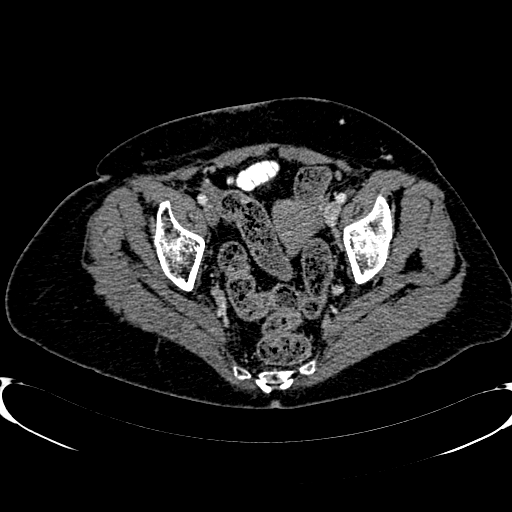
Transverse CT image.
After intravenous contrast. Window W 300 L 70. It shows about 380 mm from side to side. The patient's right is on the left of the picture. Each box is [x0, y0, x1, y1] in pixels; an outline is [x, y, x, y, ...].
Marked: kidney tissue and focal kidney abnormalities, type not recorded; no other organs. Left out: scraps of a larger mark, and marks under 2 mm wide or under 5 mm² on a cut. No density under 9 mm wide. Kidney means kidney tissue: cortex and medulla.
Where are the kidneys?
This slice is roughly 13 cm below the level of the kidneys and shows no kidney.
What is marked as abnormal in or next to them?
None.